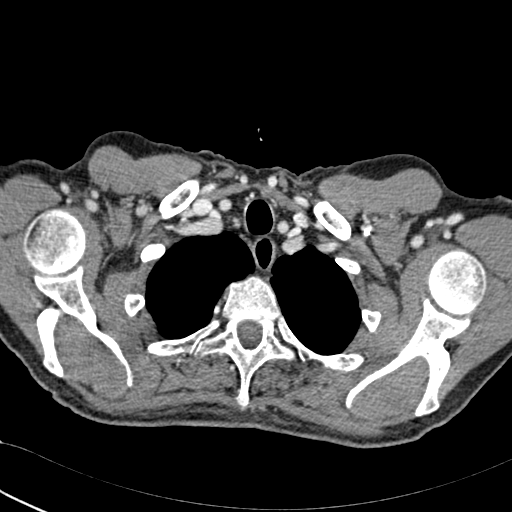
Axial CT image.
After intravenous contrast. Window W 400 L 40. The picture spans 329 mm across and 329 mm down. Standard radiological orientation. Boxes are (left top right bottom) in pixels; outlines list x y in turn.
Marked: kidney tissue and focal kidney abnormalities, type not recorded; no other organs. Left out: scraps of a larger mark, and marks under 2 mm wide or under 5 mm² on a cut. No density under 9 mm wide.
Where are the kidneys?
The slice lies above the level of the kidney, by about 26 cm; no kidney tissue is cut.
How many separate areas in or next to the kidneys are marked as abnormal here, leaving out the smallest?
None.